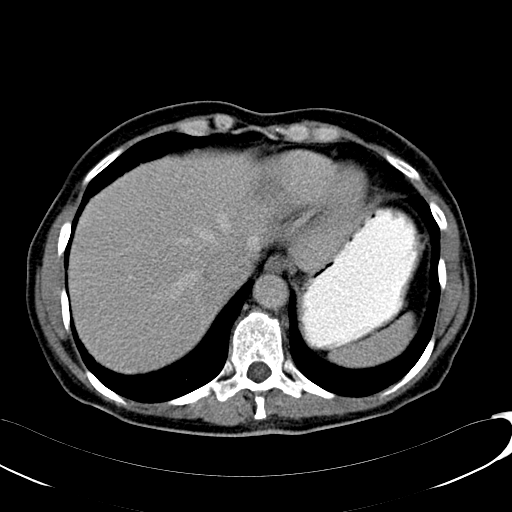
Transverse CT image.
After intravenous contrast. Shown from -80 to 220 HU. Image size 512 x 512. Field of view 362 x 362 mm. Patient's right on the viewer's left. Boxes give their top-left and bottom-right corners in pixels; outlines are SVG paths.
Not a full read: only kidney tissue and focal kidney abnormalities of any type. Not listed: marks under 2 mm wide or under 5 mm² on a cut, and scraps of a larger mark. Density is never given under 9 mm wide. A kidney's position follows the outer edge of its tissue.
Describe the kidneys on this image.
No kidney is on this slice, which lies less than 3 cm above the level of the kidneys.